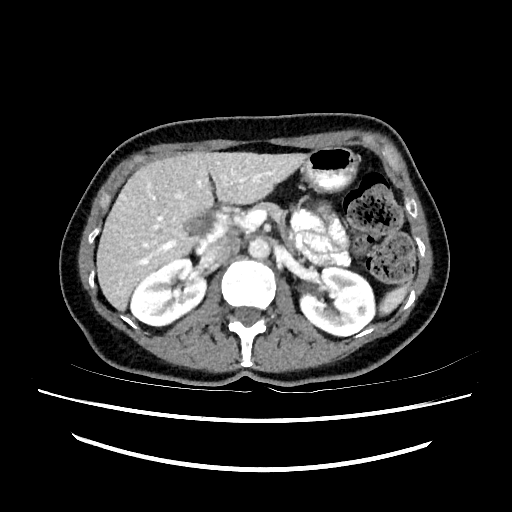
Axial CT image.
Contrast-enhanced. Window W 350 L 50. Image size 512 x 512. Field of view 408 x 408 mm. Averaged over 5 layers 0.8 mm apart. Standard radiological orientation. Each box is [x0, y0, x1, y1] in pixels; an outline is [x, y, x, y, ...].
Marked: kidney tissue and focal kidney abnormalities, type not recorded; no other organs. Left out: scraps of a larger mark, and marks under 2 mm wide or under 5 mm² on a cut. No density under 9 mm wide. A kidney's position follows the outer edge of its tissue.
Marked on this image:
Right kidney tissue: outline [181, 258, 186, 258, 192, 262, 190, 274, 184, 281, 178, 281, 175, 285, 172, 286, 175, 287, 180, 286, 183, 291, 186, 285, 200, 280, 205, 280, 207, 283, 207, 288, 204, 297, 194, 308, 177, 320, 170, 323, 161, 326, 153, 326, 137, 319, 131, 312, 131, 300, 134, 295, 135, 289, 145, 278, 170, 262], at the level of its middle third. Left kidney tissue: outline [328, 267, 337, 267, 345, 269, 348, 272, 359, 274, 366, 280, 372, 289, 375, 302, 375, 315, 373, 319, 366, 326, 363, 327, 360, 330, 360, 332, 356, 334, 350, 336, 334, 336, 310, 321, 302, 313, 300, 309, 301, 295, 311, 294, 319, 300, 325, 300, 326, 304, 330, 305, 335, 313, 339, 313, 335, 305, 335, 296, 333, 294, 328, 294, 330, 291, 327, 289, 322, 281, 322, 270], cut through its middle third.
No lesion is recorded in either kidney on this cut.